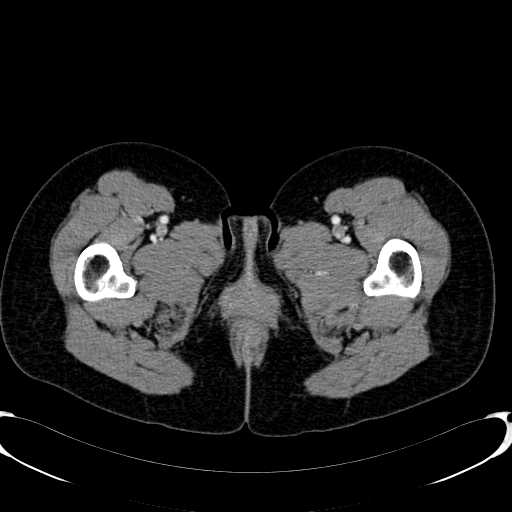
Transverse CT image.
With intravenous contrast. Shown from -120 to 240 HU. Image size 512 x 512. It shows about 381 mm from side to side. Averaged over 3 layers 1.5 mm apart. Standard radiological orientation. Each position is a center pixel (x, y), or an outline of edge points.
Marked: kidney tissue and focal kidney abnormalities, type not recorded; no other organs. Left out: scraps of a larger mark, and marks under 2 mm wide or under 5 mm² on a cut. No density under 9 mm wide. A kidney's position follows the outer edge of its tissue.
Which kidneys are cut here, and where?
This slice is about 25 cm below the level of the kidneys and shows no kidney.
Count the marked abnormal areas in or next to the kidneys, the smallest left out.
None.